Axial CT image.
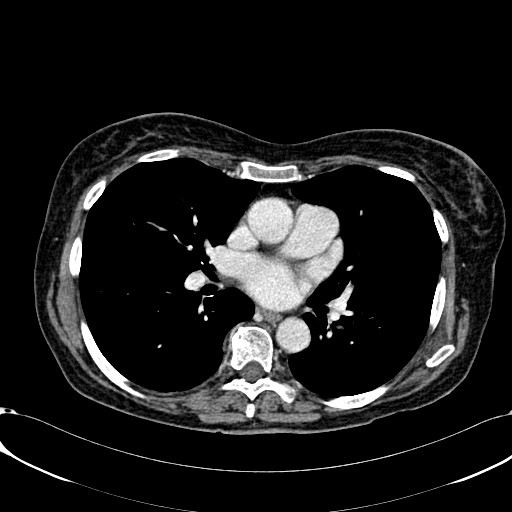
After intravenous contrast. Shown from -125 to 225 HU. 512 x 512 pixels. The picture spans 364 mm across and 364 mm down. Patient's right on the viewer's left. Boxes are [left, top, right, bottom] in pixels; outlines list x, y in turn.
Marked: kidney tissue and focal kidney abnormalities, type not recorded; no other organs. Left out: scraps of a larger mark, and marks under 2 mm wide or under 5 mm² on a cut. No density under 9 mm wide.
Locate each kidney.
The slice lies above the level of the kidneys, by roughly 15 cm; no kidney tissue is cut.
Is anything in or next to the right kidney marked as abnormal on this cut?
No.
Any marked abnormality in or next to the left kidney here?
No.